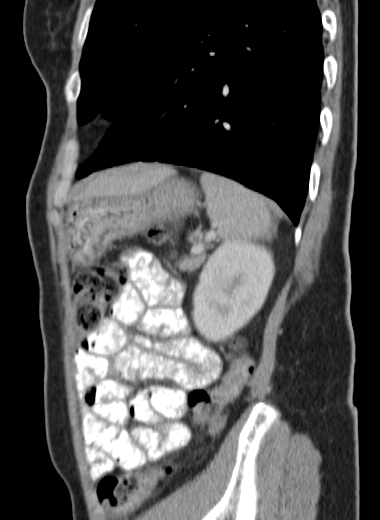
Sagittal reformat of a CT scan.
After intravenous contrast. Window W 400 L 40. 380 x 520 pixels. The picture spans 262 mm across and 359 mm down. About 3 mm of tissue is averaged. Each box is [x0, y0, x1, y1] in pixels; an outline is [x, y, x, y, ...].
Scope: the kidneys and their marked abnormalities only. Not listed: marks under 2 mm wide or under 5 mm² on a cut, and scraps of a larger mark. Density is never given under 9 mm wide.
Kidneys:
The left renal parenchyma is at [191, 240, 276, 344].
No focal abnormality is recorded in the left kidney on this cut.